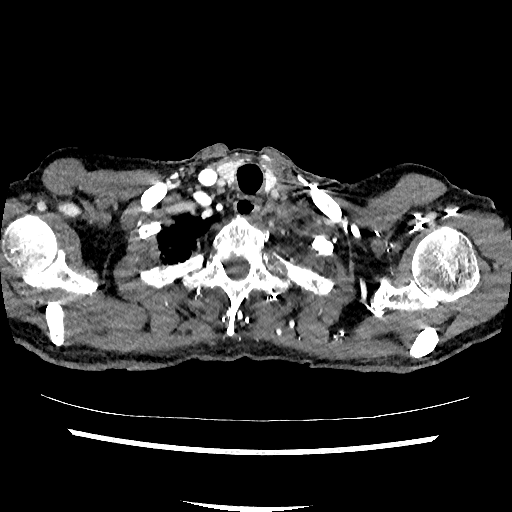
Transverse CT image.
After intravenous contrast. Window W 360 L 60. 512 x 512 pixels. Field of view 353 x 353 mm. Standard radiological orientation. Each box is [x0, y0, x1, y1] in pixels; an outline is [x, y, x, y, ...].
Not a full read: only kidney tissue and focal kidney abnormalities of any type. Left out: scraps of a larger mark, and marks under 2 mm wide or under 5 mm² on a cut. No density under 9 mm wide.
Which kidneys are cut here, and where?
No kidney is on this slice, which lies roughly 23 cm above the level of the kidneys.
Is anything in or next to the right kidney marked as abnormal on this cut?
No.
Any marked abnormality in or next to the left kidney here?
No.